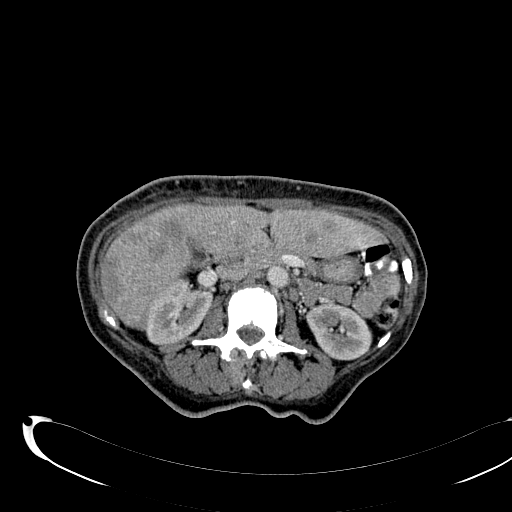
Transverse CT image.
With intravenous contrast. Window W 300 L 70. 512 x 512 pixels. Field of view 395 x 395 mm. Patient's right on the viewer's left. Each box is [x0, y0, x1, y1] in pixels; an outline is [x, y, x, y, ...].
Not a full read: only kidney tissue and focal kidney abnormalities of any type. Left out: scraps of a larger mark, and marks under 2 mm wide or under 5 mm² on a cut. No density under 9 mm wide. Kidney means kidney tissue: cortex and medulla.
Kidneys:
Right kidney [145, 278, 214, 346]. Left kidney [306, 304, 374, 361]; the slice crosses its lower pole.
No lesion is recorded in either kidney on this cut.